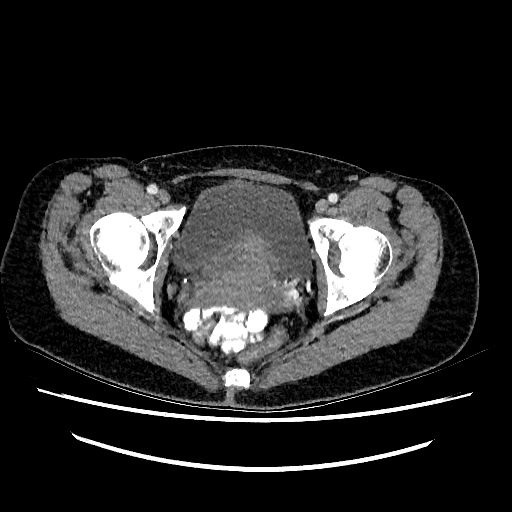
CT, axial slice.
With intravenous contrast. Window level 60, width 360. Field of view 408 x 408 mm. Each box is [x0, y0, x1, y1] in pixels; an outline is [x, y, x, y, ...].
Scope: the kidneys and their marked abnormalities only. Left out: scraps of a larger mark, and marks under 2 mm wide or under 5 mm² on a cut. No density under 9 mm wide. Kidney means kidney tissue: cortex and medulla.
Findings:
The slice lies below the level of the kidneys, by about 18 cm; no kidney tissue is cut.